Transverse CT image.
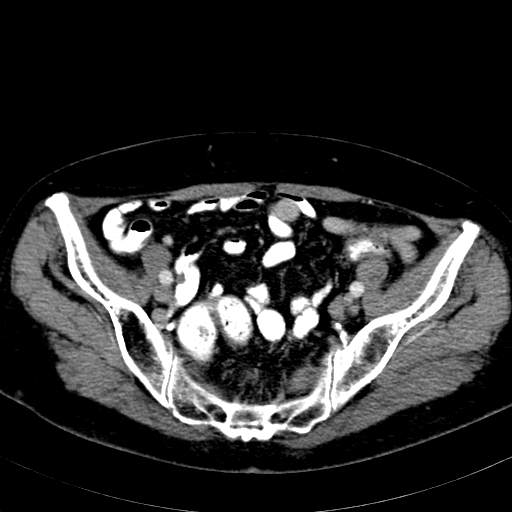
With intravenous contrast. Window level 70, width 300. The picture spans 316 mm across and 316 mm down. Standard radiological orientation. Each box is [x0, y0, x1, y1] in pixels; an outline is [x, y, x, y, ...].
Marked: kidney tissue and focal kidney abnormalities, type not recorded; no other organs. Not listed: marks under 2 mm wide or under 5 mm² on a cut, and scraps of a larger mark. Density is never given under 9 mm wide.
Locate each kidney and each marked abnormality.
This slice is roughly 11 cm below the level of the kidneys and shows no kidney.